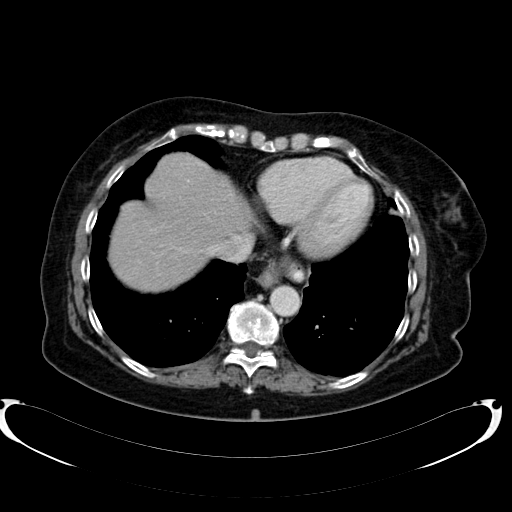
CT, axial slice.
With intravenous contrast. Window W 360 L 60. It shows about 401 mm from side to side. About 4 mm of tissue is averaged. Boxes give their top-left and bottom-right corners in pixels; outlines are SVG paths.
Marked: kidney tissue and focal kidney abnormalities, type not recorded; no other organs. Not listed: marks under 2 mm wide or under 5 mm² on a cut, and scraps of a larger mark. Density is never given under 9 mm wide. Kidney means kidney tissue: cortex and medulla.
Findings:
The slice lies above the level of the kidneys, by roughly 5 cm; no kidney tissue is cut.